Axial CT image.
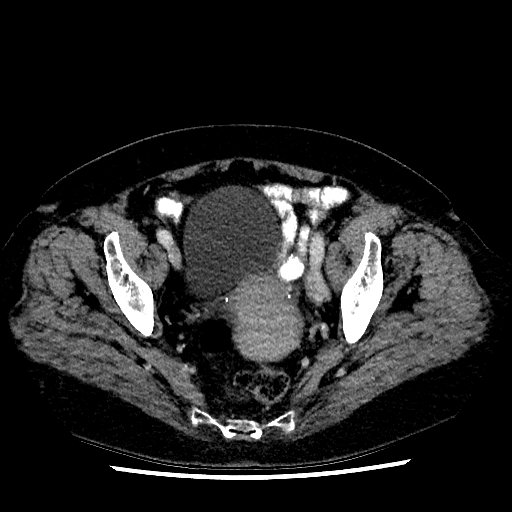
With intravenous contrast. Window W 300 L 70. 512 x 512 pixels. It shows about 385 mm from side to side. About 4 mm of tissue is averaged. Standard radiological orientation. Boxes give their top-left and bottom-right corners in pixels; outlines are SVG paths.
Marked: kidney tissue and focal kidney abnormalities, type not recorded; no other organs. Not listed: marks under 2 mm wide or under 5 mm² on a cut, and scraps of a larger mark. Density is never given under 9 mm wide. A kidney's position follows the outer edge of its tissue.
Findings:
The slice lies below the level of the kidneys, by about 13 cm; no kidney tissue is cut.